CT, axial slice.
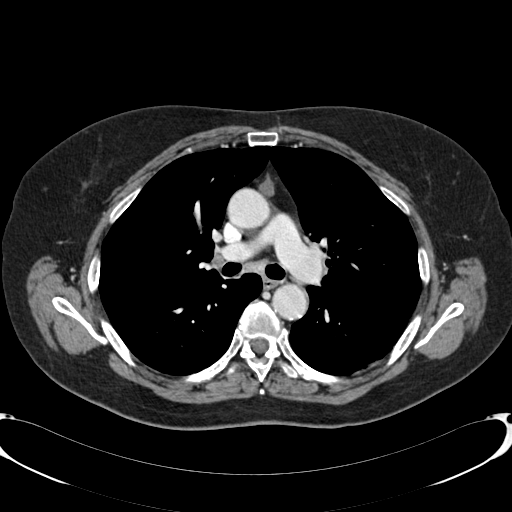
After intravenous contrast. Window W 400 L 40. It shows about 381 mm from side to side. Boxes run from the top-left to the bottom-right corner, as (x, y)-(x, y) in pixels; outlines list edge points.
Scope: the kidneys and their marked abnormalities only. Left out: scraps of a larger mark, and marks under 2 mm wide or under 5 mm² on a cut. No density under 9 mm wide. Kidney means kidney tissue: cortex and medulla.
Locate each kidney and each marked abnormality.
The slice lies above the level of the kidney, by about 15 cm; no kidney tissue is cut.